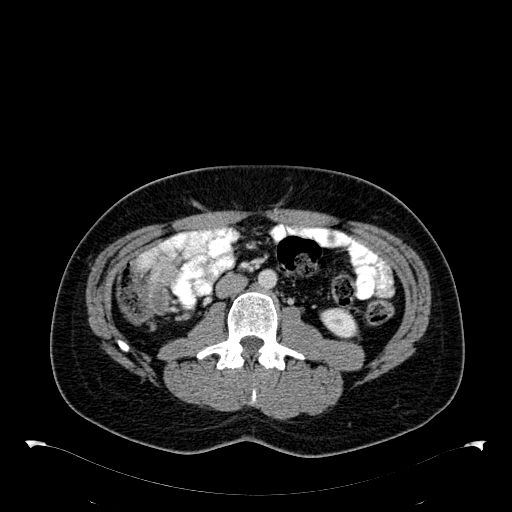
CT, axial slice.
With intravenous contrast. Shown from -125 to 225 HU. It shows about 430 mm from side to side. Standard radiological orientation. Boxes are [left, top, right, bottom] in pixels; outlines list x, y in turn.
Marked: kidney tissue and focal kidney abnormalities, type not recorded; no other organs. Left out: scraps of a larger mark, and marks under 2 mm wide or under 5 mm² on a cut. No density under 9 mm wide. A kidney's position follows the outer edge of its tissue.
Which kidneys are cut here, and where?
The right kidney is not seen on this cut. Left kidney tissue: outline [336, 307, 343, 308, 344, 310, 348, 311, 354, 317, 358, 327, 358, 335, 357, 336, 349, 339, 338, 337, 334, 333, 327, 329, 323, 322, 321, 321, 320, 318, 321, 311], at the level of its lower pole.
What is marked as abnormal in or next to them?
The left kidney shows no marked abnormality here.